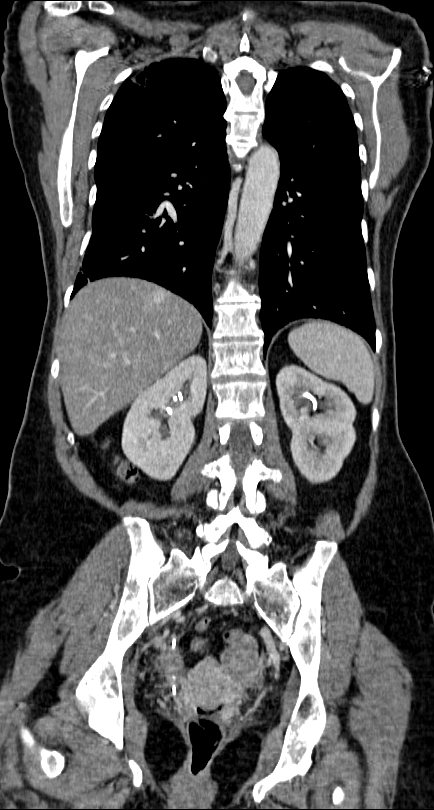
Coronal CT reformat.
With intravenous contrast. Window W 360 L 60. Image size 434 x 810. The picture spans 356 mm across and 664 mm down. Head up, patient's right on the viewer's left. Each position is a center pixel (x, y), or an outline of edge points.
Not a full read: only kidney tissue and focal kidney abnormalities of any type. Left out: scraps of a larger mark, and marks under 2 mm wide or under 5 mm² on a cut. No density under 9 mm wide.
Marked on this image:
Right kidney tissue: outline (195, 355) (203, 358) (207, 366) (207, 391) (201, 410) (198, 415) (191, 418) (193, 427) (195, 430) (194, 439) (192, 441) (190, 449) (181, 462) (178, 470) (172, 479) (166, 481) (153, 479) (129, 459) (126, 453) (123, 451) (122, 435) (127, 415) (131, 406) (135, 403) (138, 397) (146, 389) (161, 379) (164, 375) (171, 371) (178, 364) (187, 360) (189, 357) (193, 357). Left kidney tissue: outline (290, 364) (294, 364) (298, 367) (301, 367) (309, 371) (313, 375) (316, 375) (319, 378) (321, 378) (324, 382) (329, 382) (337, 386) (346, 393) (356, 409) (356, 419) (353, 424) (353, 426) (356, 431) (355, 444) (352, 447) (352, 450) (346, 458) (340, 471) (333, 479) (325, 483) (312, 483) (309, 481) (297, 468) (291, 454) (292, 433) (291, 429) (285, 423) (283, 415) (281, 413) (280, 400) (277, 392) (278, 373) (285, 366) (288, 366).
No abnormality is recorded in either kidney on this cut.